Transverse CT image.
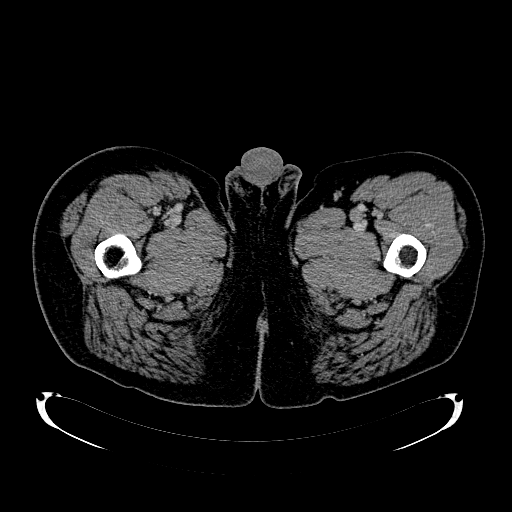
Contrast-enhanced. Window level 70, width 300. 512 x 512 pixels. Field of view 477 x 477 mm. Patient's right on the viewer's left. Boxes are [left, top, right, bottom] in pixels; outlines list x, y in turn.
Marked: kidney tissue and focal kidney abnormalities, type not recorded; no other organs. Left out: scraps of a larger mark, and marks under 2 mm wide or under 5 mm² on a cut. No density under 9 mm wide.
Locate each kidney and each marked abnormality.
The slice lies below the level of the kidneys, by roughly 29 cm; no kidney tissue is cut.